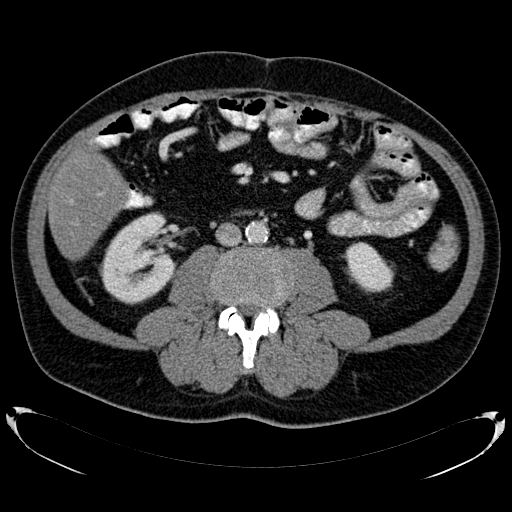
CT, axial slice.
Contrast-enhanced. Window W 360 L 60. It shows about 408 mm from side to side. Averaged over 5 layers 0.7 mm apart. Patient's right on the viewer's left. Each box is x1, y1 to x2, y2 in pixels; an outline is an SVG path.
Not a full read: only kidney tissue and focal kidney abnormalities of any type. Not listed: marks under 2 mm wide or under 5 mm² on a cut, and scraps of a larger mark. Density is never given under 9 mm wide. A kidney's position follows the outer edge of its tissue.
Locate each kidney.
Right kidney x1=100 y1=211 x2=176 y2=304, at the level of its mid portion. Left kidney tissue: x1=344 y1=240 x2=395 y2=294, cut through its lower pole.
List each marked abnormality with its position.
No focal abnormality is recorded in either kidney on this cut.